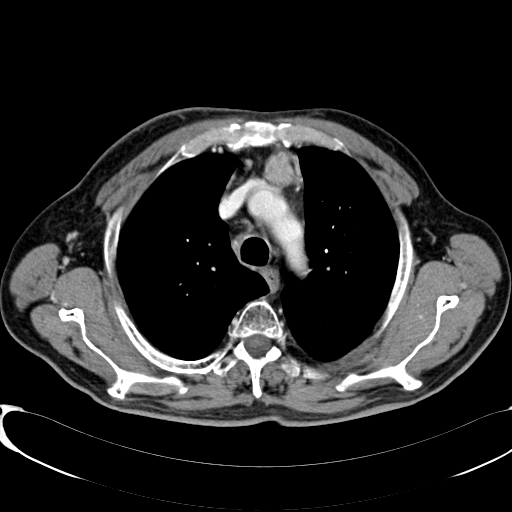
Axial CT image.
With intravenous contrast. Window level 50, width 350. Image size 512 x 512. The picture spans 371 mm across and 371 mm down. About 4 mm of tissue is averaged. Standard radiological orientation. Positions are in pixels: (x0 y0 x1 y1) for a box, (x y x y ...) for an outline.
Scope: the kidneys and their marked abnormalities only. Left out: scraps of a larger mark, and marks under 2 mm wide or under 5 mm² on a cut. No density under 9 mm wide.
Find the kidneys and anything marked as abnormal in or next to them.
No kidney is on this slice, which lies about 19 cm above the level of the kidneys.